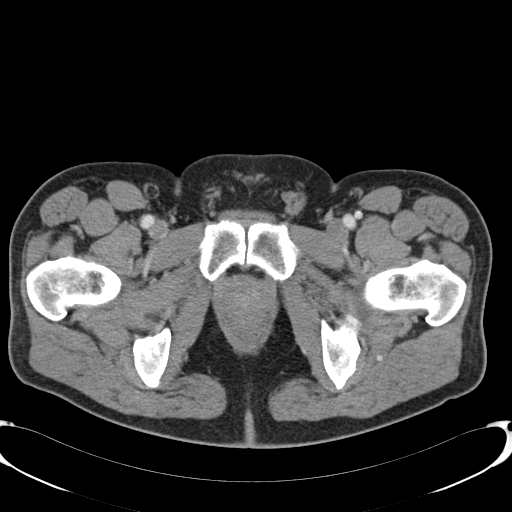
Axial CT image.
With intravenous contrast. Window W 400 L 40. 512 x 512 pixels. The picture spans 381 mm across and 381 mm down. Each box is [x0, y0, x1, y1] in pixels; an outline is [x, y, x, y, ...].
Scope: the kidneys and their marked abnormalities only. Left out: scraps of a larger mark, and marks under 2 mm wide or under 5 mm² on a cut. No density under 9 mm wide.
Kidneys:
This slice is about 23 cm below the level of the kidneys and shows no kidney.